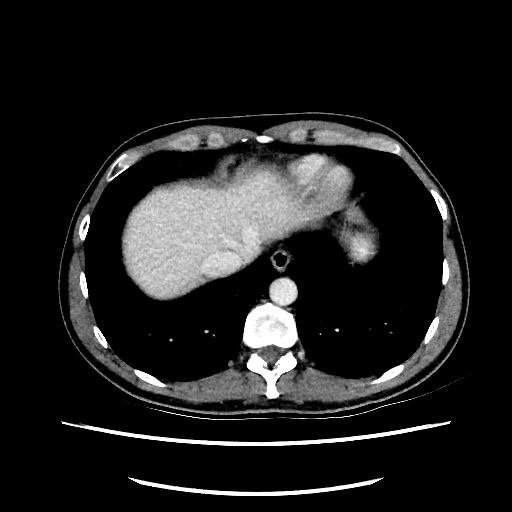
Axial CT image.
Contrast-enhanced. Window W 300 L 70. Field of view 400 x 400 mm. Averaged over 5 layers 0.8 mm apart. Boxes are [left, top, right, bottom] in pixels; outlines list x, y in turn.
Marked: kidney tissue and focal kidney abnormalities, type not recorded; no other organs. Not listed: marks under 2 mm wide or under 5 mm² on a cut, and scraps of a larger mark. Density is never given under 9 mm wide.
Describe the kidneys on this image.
The slice lies above the level of the kidneys, by roughly 6 cm; no kidney tissue is cut.